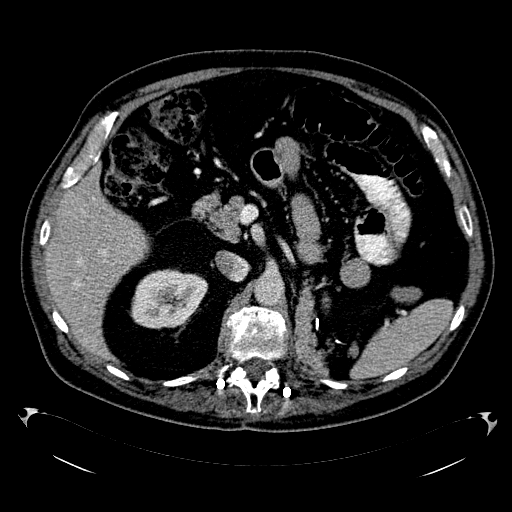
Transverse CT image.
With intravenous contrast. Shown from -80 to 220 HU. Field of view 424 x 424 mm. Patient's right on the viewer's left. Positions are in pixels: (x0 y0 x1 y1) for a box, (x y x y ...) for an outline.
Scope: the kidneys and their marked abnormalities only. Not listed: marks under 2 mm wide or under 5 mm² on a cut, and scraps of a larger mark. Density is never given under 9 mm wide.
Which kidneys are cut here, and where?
The right renal parenchyma is at (129 267 210 330), at the level of its upper pole. No left kidney on this image.
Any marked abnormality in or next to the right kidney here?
No. The right kidney shows no marked abnormality here.
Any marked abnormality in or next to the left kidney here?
No.